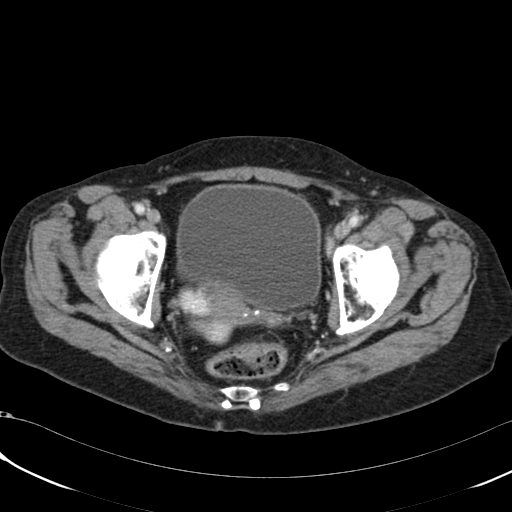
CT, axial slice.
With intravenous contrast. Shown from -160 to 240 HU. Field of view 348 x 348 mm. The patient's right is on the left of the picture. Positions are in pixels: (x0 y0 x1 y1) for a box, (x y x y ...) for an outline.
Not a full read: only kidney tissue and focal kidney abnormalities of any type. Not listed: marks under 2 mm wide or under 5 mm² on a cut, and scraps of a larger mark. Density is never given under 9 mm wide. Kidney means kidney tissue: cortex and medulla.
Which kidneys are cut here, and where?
This slice is roughly 14 cm below the level of the kidneys and shows no kidney.
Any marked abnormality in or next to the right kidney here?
No.
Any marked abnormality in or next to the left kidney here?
No.